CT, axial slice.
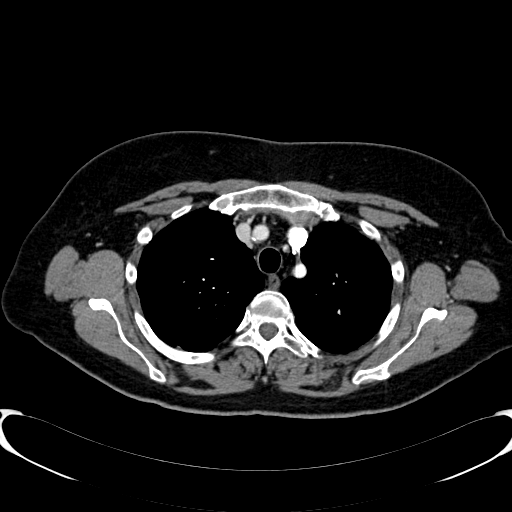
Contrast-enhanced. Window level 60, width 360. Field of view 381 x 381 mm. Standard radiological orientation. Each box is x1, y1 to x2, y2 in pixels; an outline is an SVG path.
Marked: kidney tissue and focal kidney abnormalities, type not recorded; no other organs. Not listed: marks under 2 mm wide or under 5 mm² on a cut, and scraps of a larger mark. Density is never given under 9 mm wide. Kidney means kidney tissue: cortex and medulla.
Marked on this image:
No kidney is on this slice, which lies roughly 24 cm above the level of the kidneys.